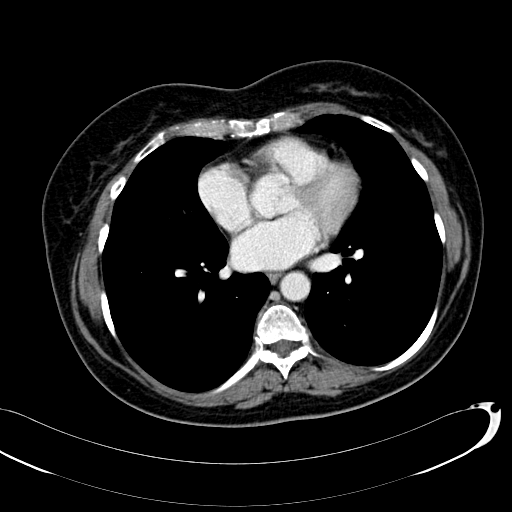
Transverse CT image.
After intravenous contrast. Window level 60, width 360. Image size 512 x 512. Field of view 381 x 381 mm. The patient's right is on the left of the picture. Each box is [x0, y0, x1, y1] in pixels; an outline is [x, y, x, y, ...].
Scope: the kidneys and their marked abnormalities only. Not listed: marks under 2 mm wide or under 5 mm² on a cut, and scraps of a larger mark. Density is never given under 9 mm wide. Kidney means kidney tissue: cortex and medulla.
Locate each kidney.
This slice is about 12 cm above the level of the kidneys and shows no kidney.
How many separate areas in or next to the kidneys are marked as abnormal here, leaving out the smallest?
None.